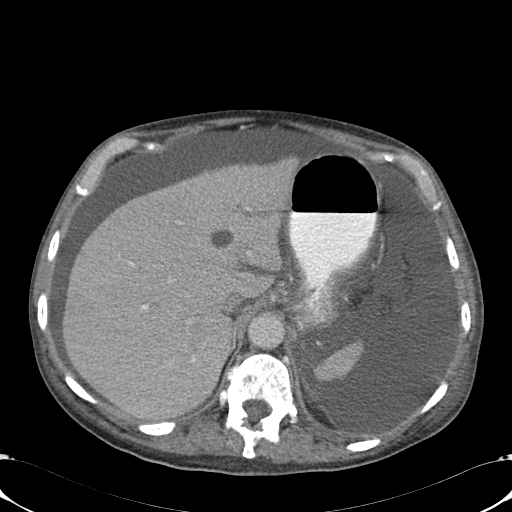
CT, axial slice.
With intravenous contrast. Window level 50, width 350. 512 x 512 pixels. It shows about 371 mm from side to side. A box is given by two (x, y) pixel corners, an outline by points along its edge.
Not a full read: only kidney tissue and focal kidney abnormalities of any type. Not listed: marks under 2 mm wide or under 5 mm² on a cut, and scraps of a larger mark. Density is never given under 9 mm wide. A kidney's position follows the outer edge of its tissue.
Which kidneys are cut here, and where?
The slice lies above the level of the kidneys, by about 4 cm; no kidney tissue is cut.
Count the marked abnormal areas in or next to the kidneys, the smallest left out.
None.